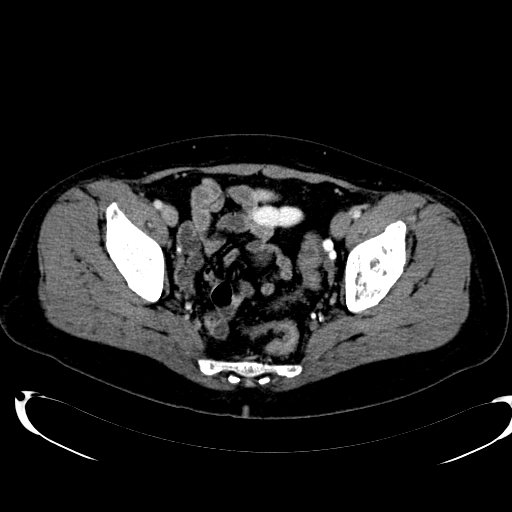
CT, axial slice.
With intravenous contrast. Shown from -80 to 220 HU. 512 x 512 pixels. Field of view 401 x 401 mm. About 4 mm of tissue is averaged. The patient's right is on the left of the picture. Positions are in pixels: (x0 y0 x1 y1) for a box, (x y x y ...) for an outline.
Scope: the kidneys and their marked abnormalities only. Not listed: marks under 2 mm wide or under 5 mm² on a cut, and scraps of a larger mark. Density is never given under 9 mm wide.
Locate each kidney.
This slice is roughly 10 cm below the level of the kidneys and shows no kidney.
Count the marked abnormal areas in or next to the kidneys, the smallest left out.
None.